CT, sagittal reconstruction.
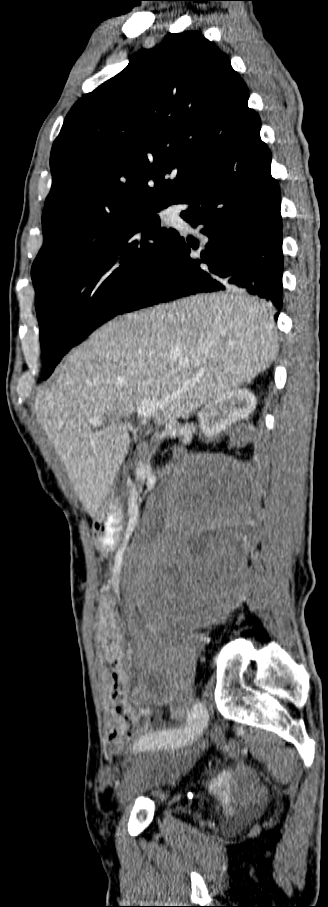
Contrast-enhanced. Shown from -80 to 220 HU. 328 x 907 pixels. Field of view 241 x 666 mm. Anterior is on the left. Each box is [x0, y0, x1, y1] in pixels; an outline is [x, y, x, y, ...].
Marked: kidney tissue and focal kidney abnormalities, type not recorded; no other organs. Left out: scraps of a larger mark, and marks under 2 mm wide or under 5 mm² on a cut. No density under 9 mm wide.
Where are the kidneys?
The right renal parenchyma is at [197, 386, 258, 443].
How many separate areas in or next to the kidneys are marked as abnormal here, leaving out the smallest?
None.
No focal abnormality is marked in the right kidney on this image.